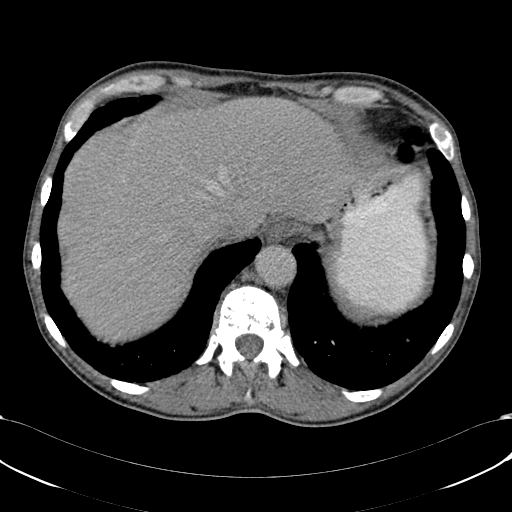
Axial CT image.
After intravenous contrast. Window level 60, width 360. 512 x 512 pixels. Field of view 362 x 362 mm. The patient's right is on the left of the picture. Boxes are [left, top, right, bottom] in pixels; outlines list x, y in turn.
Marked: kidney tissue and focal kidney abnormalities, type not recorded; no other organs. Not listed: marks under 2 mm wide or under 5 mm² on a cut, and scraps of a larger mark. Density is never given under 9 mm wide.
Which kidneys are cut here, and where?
The slice lies above the level of the kidneys, by less than 3 cm; no kidney tissue is cut.
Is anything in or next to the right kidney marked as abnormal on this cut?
No.
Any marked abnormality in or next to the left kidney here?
No.